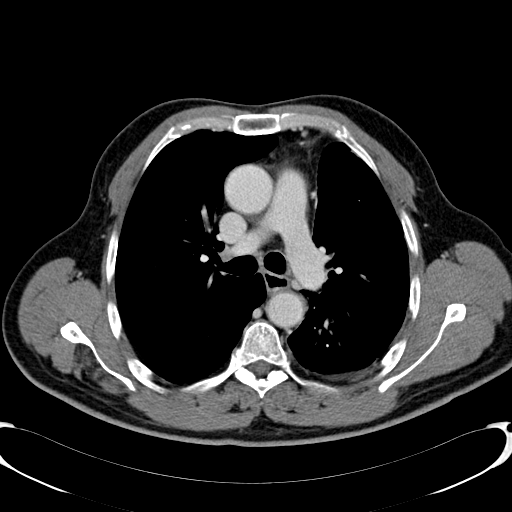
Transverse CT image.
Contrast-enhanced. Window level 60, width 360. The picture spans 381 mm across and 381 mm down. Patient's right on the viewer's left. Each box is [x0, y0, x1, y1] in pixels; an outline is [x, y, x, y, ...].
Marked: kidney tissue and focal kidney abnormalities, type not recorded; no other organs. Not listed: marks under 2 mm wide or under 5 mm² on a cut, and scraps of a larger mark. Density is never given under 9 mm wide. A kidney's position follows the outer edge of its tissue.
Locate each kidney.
This slice is about 18 cm above the level of the kidneys and shows no kidney.
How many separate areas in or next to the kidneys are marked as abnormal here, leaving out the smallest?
None.